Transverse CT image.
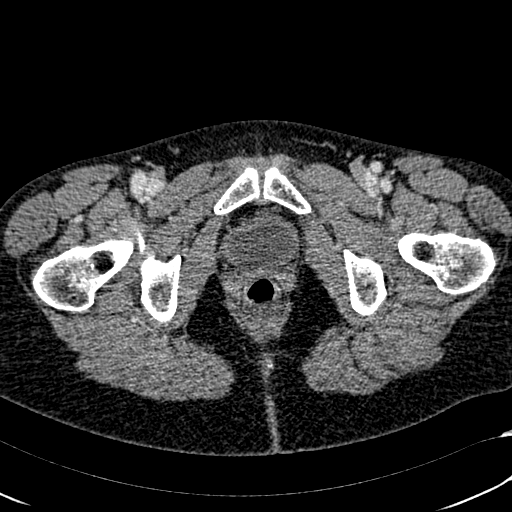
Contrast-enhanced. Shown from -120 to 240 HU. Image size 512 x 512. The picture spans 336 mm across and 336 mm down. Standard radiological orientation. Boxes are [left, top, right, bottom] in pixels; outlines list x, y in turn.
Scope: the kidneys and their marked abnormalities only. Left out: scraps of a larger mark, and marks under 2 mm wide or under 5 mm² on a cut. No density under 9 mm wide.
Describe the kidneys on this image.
No kidney is on this slice, which lies about 18 cm below the level of the kidneys.